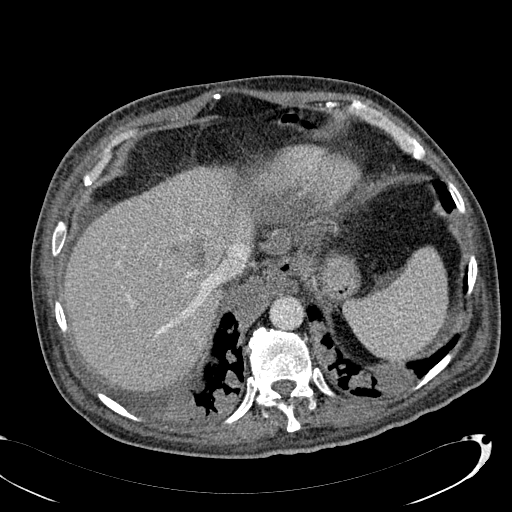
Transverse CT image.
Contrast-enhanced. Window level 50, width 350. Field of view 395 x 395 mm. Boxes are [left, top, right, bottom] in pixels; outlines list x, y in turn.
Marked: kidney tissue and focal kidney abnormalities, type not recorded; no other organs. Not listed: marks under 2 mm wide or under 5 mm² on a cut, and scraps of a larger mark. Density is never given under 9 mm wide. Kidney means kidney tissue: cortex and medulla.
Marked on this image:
This slice is about 3 cm above the level of the kidneys and shows no kidney.